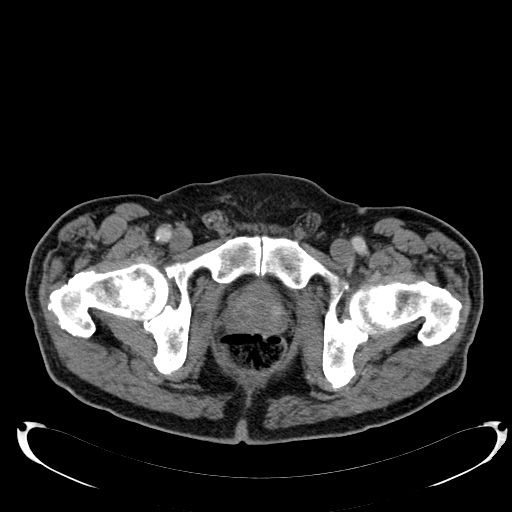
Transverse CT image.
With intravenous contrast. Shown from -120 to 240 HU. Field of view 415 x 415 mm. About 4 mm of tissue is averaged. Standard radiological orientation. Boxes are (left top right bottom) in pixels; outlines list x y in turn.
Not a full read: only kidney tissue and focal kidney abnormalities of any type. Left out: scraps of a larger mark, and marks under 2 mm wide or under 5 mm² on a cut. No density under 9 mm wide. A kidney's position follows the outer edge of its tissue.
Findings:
The slice lies below the level of the kidneys, by about 18 cm; no kidney tissue is cut.